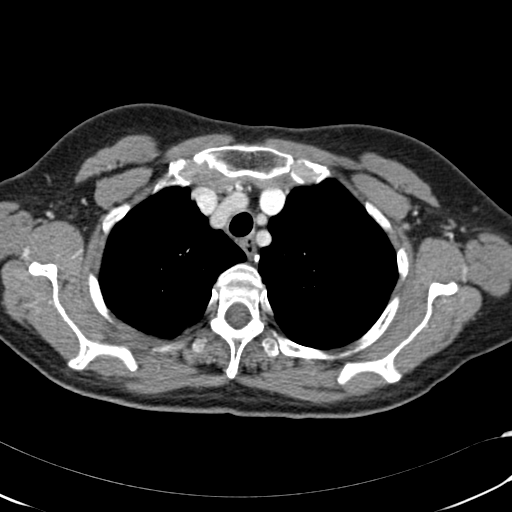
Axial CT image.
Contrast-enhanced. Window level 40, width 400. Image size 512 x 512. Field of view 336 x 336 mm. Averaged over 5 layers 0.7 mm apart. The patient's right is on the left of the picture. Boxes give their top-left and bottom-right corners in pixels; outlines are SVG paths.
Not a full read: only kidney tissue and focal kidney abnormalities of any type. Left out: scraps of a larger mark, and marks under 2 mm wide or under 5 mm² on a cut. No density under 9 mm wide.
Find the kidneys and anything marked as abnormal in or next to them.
The slice lies above the level of the kidneys, by about 22 cm; no kidney tissue is cut.